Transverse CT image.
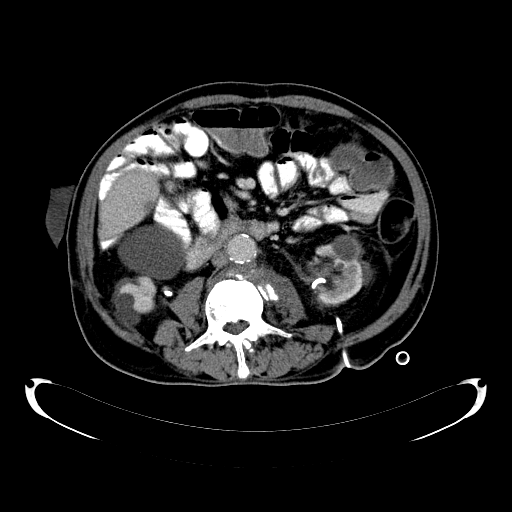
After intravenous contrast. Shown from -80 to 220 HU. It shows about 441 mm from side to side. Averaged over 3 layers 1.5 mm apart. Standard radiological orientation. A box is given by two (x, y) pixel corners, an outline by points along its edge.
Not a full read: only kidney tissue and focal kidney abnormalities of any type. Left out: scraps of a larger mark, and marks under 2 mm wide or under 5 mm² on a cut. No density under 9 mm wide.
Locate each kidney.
Right kidney tissue: outline (136, 272) (153, 277) (151, 281) (157, 291) (156, 299) (152, 308) (141, 314) (134, 309) (135, 303) (134, 298) (129, 294) (120, 292) (123, 284) (132, 279) (135, 280) (137, 279). Left kidney tissue: in two parts, outline (332, 240) (334, 241) (332, 248) (334, 253) (337, 257) (342, 260) (342, 262) (340, 262) (336, 265) (334, 265) (334, 260) (333, 258) (334, 258) (333, 257) (332, 256) (328, 258) (319, 259) (314, 253) (317, 247) (330, 242) and outline (359, 255) (361, 267) (363, 269) (364, 274) (364, 286) (360, 291) (351, 299) (338, 306) (323, 306) (317, 303) (315, 301) (315, 296) (324, 290) (330, 289) (334, 277) (341, 274) (341, 271) (344, 268) (343, 261) (352, 261), cut through its interpolar region.
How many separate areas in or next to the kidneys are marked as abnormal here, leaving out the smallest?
Four.
- The right kidney has a focal abnormality of 43 x 25 mm, posterolateral part, outline (125, 278) (132, 279) (124, 284) (120, 291) (122, 293) (130, 294) (134, 297) (135, 300) (134, 308) (138, 312) (141, 313) (140, 322) (138, 325) (131, 328) (126, 327) (116, 318) (115, 307) (110, 301) (114, 293) (115, 284) (120, 280); about 5 HU inside, near water density.
- 57 x 46 mm focal abnormality of the right kidney, outline (148, 224) (160, 224) (168, 227) (176, 233) (183, 245) (183, 265) (173, 278) (161, 279) (133, 271) (127, 268) (119, 258) (118, 250) (122, 241) (131, 233); about 15 HU inside, near water density, lower than the kidney tissue beside it (about 95 HU).
- The left kidney has a focal abnormality of 25 x 23 mm, anterior part, outline (340, 235) (352, 235) (359, 241) (361, 251) (360, 254) (355, 260) (346, 262) (339, 259) (334, 254) (332, 248) (333, 242) (335, 238); average density 25 HU, darker than the nearby kidney tissue (about 85 HU).
- 9 x 7 mm focal abnormality of the left kidney, at (335, 261)-(345, 272).